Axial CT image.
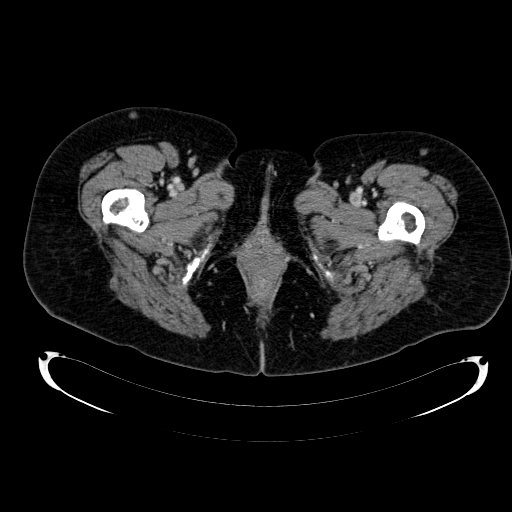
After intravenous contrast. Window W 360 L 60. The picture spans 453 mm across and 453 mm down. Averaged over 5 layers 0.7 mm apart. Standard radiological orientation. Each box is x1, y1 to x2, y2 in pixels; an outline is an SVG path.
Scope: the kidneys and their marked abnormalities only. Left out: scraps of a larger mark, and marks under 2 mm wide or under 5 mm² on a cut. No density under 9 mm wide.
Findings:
The slice lies below the level of the kidneys, by about 22 cm; no kidney tissue is cut.